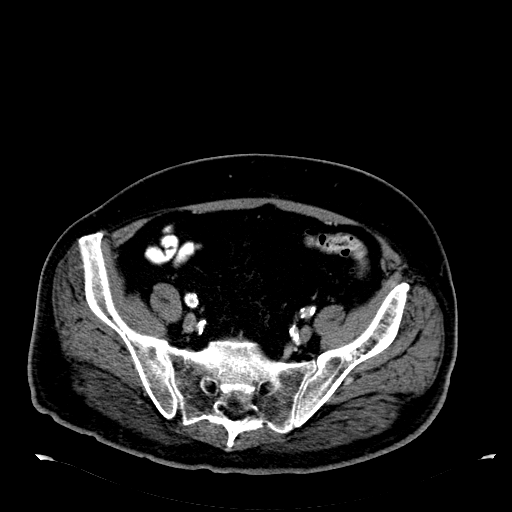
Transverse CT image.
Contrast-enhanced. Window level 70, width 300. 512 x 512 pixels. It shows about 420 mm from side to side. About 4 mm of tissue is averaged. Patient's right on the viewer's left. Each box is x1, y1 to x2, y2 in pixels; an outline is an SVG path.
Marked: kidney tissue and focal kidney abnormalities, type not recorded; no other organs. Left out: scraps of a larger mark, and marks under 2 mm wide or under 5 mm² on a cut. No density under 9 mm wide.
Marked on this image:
This slice is roughly 12 cm below the level of the kidneys and shows no kidney.